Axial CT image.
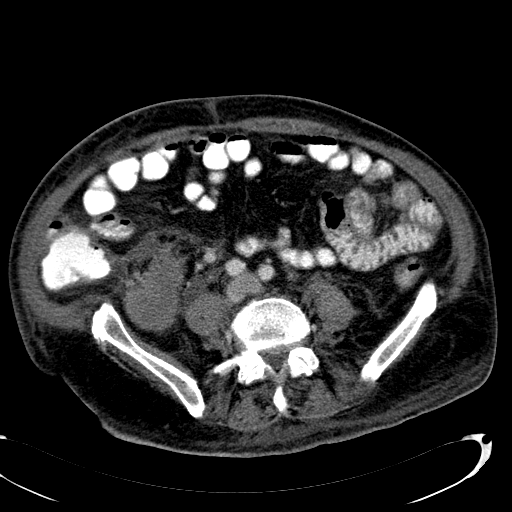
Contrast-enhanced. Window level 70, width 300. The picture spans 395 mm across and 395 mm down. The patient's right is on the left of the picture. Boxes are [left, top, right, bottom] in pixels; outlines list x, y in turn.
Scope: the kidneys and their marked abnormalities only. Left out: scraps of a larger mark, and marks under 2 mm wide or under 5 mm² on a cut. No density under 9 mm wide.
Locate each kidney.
No right kidney tissue is outlined on this cut, only the lesion. No left kidney on this image.
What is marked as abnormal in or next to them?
- The right kidney has a lesion of 62 mm, outline [167, 251, 181, 256, 186, 262, 186, 278, 184, 282, 183, 295, 180, 302, 180, 310, 177, 322, 165, 328, 149, 328, 139, 325, 130, 318, 125, 307, 123, 294, 127, 291, 133, 282, 146, 271, 148, 268, 148, 263, 151, 258]; mean about 40 HU.